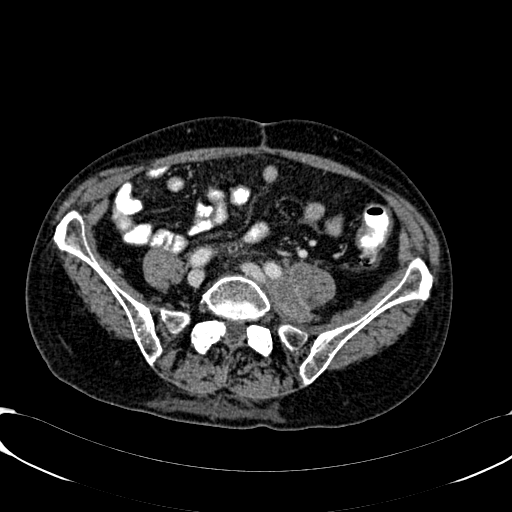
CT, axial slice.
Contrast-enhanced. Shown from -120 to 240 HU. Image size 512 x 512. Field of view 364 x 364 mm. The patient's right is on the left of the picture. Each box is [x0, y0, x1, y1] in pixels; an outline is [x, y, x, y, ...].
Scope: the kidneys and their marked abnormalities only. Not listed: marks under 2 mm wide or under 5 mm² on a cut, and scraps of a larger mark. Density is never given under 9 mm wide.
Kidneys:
No kidney is on this slice, which lies roughly 4 cm below the level of the kidneys.